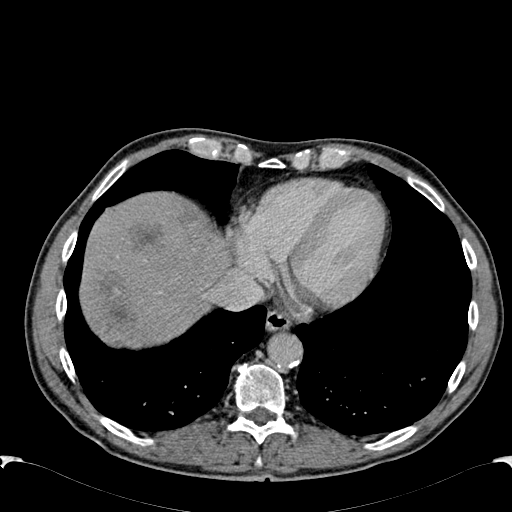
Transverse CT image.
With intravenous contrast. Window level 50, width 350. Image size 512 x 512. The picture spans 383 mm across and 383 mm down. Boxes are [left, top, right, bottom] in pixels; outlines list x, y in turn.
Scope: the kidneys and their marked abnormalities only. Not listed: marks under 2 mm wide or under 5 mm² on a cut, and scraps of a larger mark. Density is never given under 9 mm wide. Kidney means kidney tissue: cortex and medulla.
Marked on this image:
The slice lies above the level of the kidneys, by roughly 5 cm; no kidney tissue is cut.